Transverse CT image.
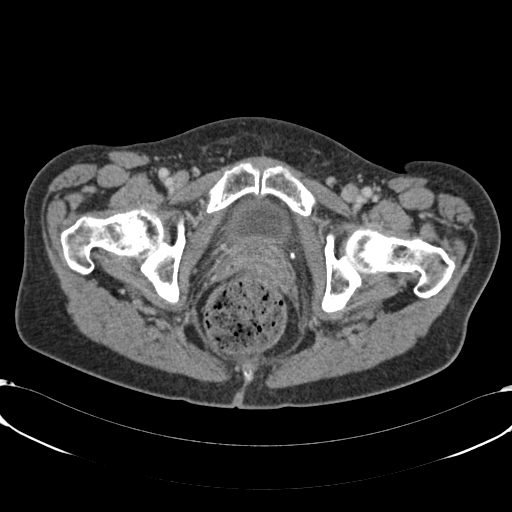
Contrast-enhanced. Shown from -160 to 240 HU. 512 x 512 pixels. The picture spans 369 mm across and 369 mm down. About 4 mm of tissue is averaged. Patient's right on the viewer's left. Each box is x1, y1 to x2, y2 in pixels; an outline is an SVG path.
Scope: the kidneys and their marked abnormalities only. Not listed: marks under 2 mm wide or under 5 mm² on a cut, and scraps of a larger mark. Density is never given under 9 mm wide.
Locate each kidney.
The slice lies below the level of the kidneys, by roughly 18 cm; no kidney tissue is cut.
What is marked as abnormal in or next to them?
None.